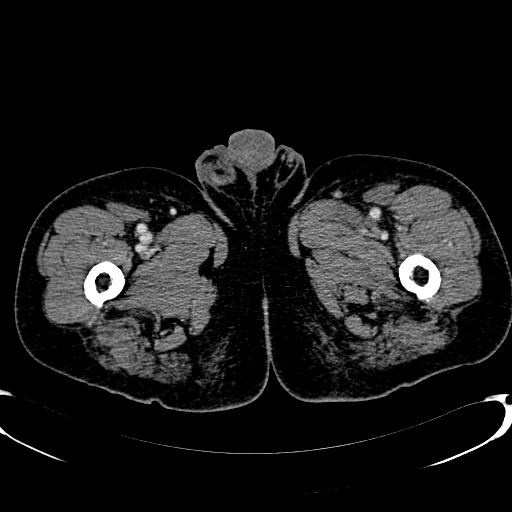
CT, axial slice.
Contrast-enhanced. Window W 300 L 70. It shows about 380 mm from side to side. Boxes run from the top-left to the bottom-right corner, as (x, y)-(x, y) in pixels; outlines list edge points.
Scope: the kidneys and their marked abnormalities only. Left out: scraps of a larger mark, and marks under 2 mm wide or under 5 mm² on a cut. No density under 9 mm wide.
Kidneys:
No kidney is on this slice, which lies about 27 cm below the level of the kidneys.